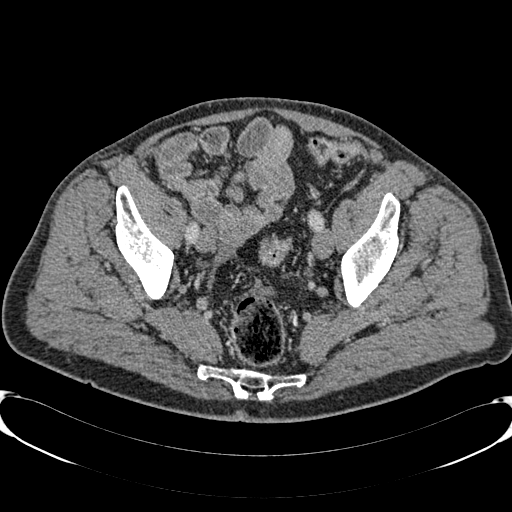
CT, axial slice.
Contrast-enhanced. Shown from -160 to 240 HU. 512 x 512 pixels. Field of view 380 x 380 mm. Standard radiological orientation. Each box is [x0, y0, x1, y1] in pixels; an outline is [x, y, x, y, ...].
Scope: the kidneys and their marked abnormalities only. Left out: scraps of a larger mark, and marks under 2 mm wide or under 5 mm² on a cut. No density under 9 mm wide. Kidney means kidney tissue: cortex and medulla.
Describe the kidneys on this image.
The slice lies below the level of the kidneys, by about 12 cm; no kidney tissue is cut.